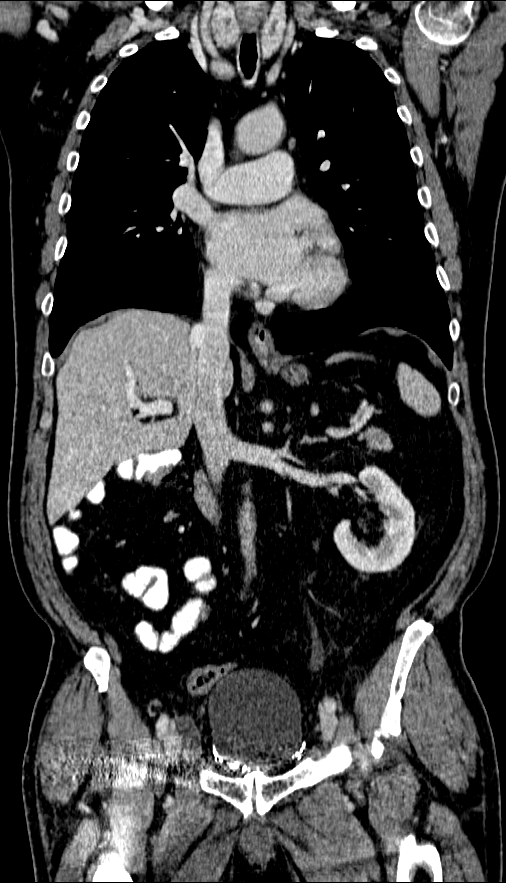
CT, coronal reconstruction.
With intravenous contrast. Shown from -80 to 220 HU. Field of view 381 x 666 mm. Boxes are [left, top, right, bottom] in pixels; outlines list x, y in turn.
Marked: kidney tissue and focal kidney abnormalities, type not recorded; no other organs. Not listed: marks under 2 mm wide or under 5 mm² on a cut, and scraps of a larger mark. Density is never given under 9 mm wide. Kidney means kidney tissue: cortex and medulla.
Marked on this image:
The right kidney is not seen on this cut. Left kidney [332, 464, 416, 575].
No focal abnormality is marked in the left kidney on this image.